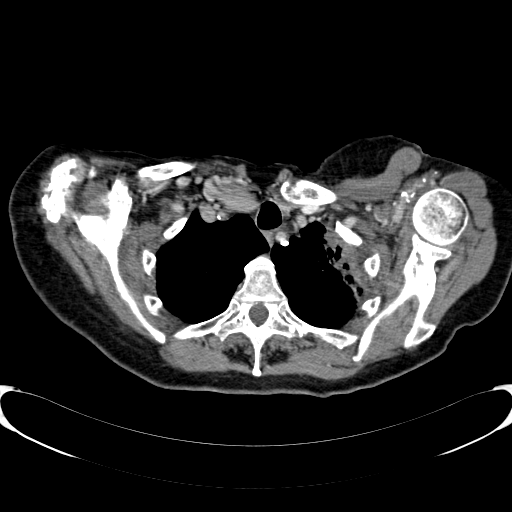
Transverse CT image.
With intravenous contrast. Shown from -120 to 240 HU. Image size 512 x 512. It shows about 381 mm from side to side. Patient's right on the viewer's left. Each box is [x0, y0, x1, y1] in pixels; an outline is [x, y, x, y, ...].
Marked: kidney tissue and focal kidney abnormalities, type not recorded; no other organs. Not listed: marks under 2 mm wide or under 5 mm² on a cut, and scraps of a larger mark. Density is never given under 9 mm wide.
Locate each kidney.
No kidney is on this slice, which lies roughly 18 cm above the level of the kidneys.
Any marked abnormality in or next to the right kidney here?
No.
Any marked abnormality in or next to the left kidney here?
No.